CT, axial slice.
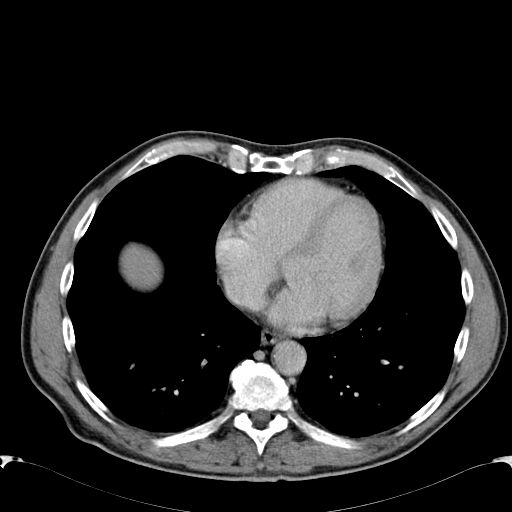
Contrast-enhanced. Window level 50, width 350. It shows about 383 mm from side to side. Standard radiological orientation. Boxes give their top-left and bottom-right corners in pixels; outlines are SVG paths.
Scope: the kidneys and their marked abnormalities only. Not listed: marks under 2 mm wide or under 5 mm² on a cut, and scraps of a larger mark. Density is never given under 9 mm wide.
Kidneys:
This slice is roughly 7 cm above the level of the kidneys and shows no kidney.